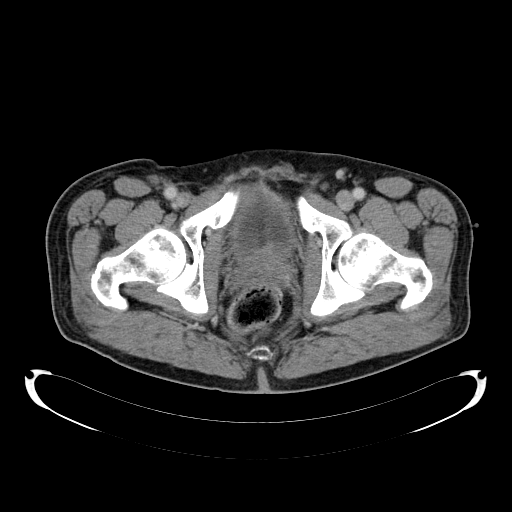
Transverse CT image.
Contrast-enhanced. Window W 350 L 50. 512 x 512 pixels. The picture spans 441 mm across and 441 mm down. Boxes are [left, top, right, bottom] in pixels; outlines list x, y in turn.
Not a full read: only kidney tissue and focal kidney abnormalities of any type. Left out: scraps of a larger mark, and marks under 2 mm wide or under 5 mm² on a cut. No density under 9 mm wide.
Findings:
The slice lies below the level of the kidneys, by about 16 cm; no kidney tissue is cut.